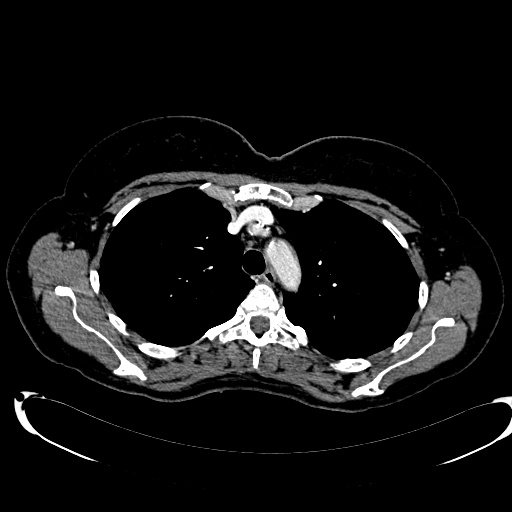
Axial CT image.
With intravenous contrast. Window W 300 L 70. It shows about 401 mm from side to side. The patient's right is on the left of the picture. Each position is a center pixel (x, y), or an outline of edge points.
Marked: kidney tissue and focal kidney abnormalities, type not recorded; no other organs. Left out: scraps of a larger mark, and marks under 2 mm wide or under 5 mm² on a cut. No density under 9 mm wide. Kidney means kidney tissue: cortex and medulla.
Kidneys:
This slice is roughly 21 cm above the level of the kidneys and shows no kidney.